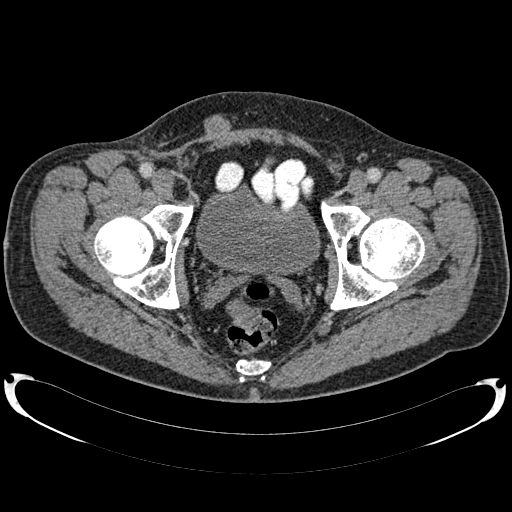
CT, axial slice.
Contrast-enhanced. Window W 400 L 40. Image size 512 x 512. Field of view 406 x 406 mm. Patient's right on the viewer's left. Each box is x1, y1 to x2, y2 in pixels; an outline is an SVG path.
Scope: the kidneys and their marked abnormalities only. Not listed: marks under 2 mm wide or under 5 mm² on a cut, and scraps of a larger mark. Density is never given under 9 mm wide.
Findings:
The slice lies below the level of the kidneys, by roughly 17 cm; no kidney tissue is cut.